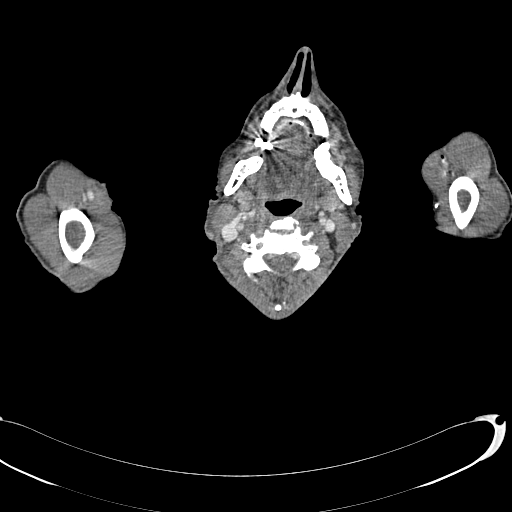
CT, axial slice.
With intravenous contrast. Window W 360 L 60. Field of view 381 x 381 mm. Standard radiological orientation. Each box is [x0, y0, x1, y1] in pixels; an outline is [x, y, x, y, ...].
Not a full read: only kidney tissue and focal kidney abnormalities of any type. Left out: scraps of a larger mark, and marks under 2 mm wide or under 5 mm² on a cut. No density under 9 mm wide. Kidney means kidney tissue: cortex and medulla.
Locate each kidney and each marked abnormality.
This slice is roughly 39 cm above the level of the kidney and shows no kidney.